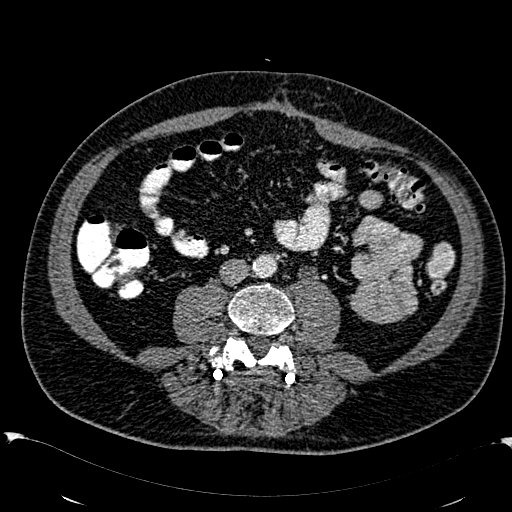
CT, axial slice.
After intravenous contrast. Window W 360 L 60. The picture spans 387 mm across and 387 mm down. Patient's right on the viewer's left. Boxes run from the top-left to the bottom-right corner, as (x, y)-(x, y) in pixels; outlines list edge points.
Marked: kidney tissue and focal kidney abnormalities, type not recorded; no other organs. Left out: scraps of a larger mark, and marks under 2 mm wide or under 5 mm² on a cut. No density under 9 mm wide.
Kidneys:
No kidney is on this slice, which lies less than 3 cm below the level of the kidneys.